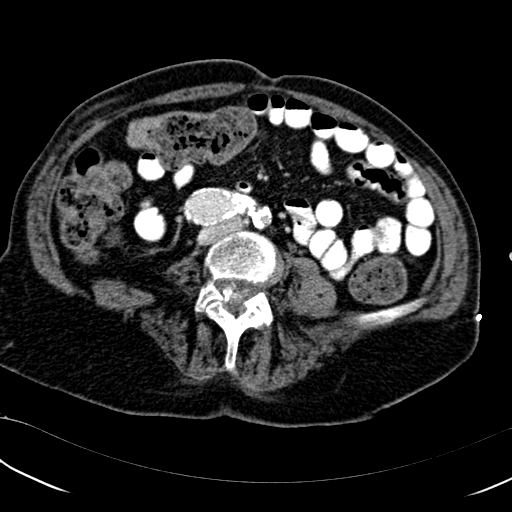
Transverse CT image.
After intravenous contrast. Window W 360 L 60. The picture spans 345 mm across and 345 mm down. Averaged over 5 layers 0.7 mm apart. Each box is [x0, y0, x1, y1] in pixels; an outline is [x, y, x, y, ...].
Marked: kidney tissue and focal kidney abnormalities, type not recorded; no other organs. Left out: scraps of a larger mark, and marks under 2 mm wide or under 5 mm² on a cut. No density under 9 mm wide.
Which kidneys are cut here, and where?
No kidney is on this slice, which lies about 3 cm below the level of the kidney.
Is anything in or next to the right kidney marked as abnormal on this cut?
No.
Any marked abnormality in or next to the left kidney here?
No.